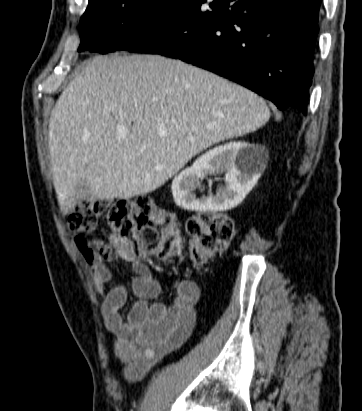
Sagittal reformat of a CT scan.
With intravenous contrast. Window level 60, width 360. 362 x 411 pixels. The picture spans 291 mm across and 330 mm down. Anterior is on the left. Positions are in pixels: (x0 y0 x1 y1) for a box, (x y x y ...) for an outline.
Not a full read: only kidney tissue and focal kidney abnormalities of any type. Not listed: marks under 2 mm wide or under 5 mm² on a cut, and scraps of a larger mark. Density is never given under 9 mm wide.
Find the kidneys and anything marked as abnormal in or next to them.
Right kidney tissue: outline (229 142 241 142 243 144 247 144 246 148 243 148 238 153 235 160 235 163 237 167 242 171 243 175 248 175 250 177 253 174 261 174 254 189 247 195 246 198 239 205 227 211 190 211 188 209 180 207 174 201 171 189 171 183 175 176 188 166 191 166 191 163 199 157 201 157 218 146 222 146).
Abnormality of the right kidney, posterior part, 28 x 25 mm, at (234 143 268 178); attenuation near 10 HU, close to water in density.